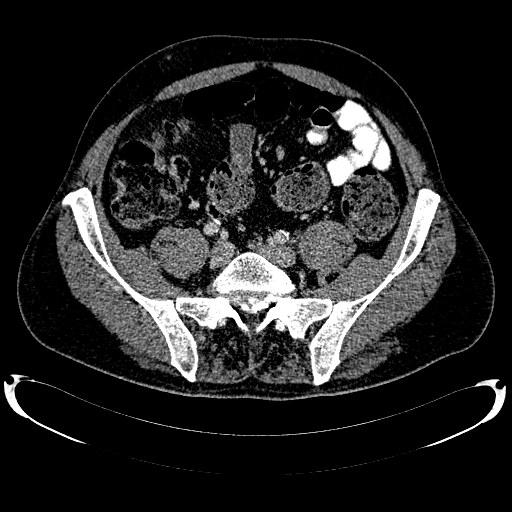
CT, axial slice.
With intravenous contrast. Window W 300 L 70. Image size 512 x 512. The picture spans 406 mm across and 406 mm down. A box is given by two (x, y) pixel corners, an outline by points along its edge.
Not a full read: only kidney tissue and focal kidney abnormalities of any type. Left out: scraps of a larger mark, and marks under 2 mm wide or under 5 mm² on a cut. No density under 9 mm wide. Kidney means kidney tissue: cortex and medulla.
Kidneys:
The slice lies below the level of the kidneys, by roughly 7 cm; no kidney tissue is cut.